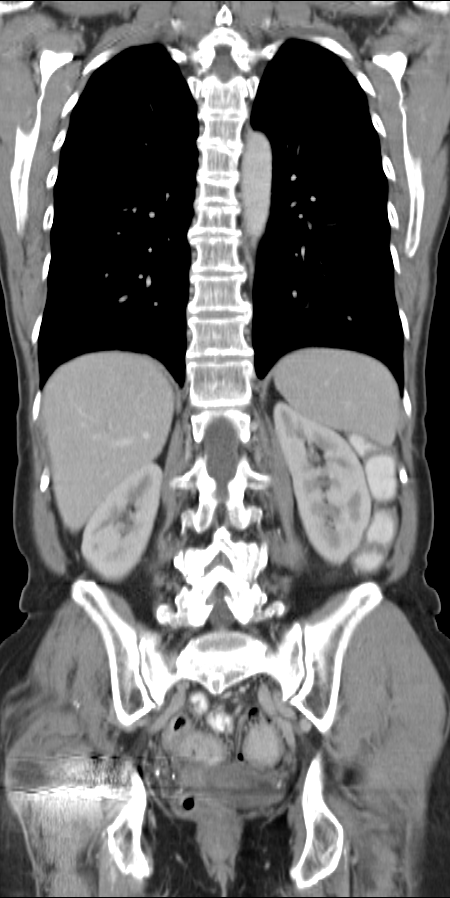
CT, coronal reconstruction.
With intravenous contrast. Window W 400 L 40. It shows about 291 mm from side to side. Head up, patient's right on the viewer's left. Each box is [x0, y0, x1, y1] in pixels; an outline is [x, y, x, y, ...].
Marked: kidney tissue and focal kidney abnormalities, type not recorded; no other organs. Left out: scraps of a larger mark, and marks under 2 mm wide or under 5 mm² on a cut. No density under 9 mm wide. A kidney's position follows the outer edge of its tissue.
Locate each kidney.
Right kidney [80, 460, 166, 582]. Left kidney [272, 401, 373, 567].
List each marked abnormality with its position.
No abnormality is recorded in either kidney on this cut.